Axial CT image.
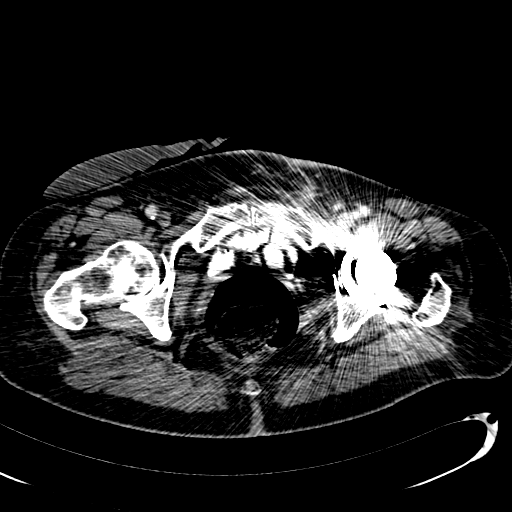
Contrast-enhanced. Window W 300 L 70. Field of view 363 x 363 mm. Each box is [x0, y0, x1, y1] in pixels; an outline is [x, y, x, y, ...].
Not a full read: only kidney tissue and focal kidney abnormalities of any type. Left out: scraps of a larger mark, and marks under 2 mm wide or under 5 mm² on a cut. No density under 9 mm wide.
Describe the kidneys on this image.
The slice lies below the level of the kidneys, by roughly 14 cm; no kidney tissue is cut.